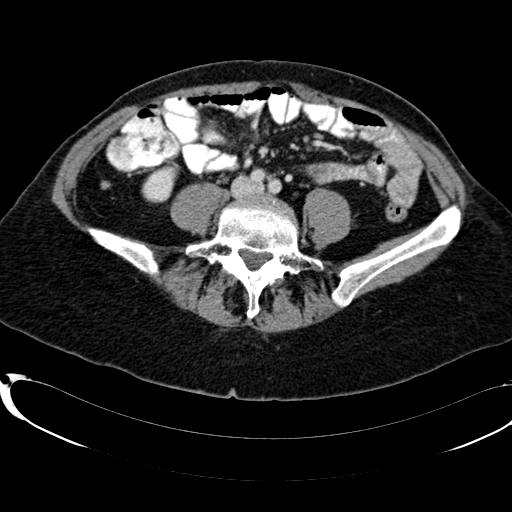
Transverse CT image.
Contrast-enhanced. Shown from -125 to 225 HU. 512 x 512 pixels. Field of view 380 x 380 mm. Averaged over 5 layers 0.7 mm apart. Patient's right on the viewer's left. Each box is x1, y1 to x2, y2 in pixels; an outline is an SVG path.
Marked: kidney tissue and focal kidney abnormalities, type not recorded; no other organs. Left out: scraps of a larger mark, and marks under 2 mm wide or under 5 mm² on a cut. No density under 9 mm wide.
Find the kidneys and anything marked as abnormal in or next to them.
The right renal parenchyma is at x1=141 y1=165 x2=179 y2=204; the slice crosses its lower third. The left kidney is not seen on this cut.
No focal abnormality is marked in the right kidney on this image.